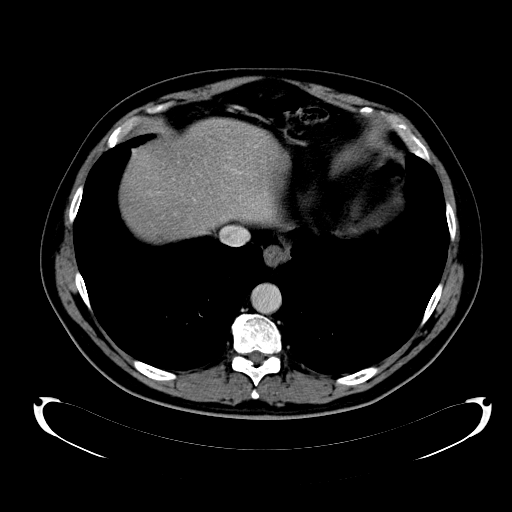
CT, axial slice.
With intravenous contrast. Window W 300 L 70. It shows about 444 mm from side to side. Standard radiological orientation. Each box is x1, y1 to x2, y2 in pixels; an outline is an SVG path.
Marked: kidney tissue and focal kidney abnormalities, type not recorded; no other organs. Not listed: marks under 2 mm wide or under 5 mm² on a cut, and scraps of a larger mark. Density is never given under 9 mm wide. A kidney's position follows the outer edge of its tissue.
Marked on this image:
No kidney is on this slice, which lies roughly 7 cm above the level of the kidneys.